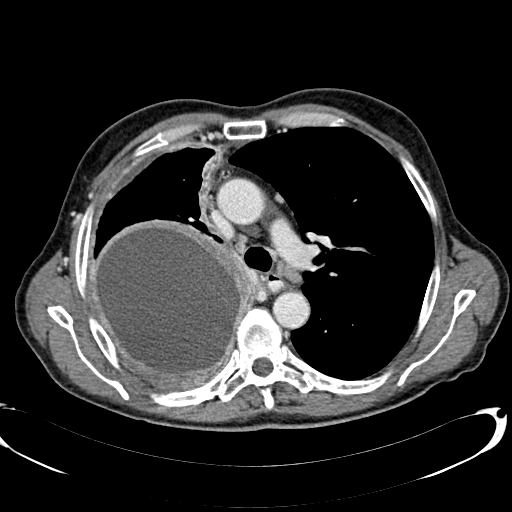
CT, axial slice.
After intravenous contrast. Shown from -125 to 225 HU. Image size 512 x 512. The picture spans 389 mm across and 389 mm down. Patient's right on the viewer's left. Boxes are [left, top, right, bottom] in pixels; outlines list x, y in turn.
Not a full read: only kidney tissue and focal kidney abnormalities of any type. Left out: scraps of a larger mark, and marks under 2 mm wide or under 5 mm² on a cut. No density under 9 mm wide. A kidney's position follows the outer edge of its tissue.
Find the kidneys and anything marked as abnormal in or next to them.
The slice lies above the level of the kidney, by roughly 18 cm; no kidney tissue is cut.